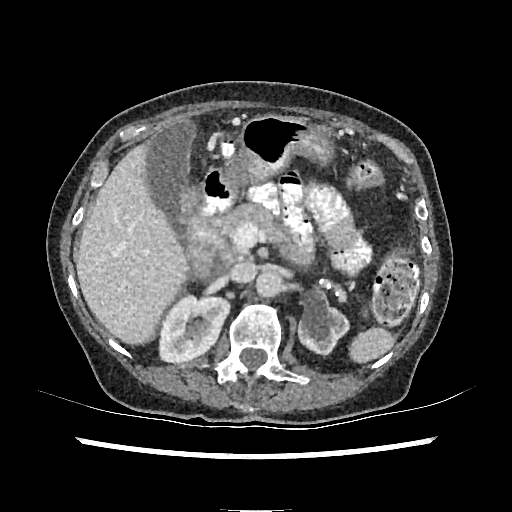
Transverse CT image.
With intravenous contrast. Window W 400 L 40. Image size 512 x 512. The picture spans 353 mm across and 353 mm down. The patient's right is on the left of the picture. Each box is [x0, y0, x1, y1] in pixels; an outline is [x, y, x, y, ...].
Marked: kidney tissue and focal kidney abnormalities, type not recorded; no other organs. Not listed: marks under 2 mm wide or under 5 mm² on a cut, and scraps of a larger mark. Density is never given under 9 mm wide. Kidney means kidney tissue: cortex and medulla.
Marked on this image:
Right kidney [158, 295, 232, 364], at the level of its upper pole. The left renal parenchyma is at [296, 306, 351, 357].
No focal abnormality is marked in either kidney on this image.